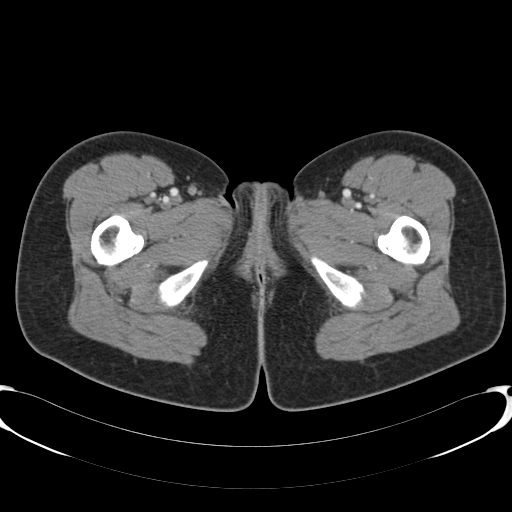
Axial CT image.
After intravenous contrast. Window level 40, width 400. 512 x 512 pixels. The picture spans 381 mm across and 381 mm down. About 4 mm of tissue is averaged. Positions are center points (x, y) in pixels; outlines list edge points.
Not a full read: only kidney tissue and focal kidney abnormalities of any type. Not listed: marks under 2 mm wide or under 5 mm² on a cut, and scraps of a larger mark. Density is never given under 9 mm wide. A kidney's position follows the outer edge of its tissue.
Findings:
The slice lies below the level of the kidneys, by roughly 21 cm; no kidney tissue is cut.